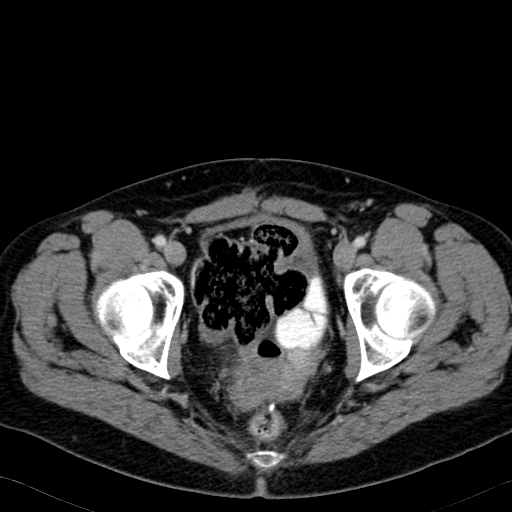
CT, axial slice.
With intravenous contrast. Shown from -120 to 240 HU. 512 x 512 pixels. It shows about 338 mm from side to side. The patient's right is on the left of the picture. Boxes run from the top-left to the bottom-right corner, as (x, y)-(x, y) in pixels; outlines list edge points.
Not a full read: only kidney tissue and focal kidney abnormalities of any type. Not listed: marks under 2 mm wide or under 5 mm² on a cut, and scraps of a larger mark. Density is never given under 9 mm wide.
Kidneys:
The slice lies below the level of the kidneys, by about 15 cm; no kidney tissue is cut.